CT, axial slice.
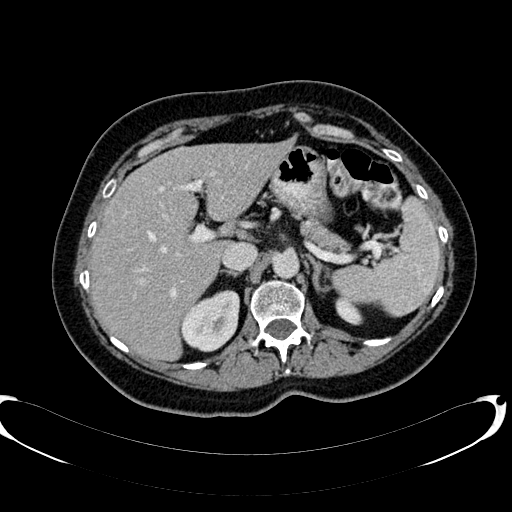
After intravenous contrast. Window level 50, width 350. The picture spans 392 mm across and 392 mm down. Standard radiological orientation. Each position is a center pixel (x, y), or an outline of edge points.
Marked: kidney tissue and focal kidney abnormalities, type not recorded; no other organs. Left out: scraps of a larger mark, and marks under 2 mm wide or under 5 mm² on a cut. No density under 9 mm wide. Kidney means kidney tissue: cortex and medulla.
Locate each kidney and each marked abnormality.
Right kidney tissue: outline (225, 291) (232, 291) (233, 293) (238, 295) (240, 299) (238, 325) (230, 340) (222, 346) (220, 346) (220, 348) (212, 351) (202, 351) (198, 347) (193, 347) (189, 345) (188, 342) (185, 340) (183, 333) (183, 323) (185, 316) (193, 307) (195, 307) (202, 300) (212, 298) (213, 296) (219, 293) (224, 293), at the level of its upper pole. Left kidney tissue: outline (338, 299) (350, 300) (357, 307) (359, 314) (362, 317) (362, 321) (359, 324) (351, 324) (348, 321) (342, 319) (338, 315) (336, 307) (336, 303), cut through its upper pole.
No focal lesion is recorded in either kidney on this cut.